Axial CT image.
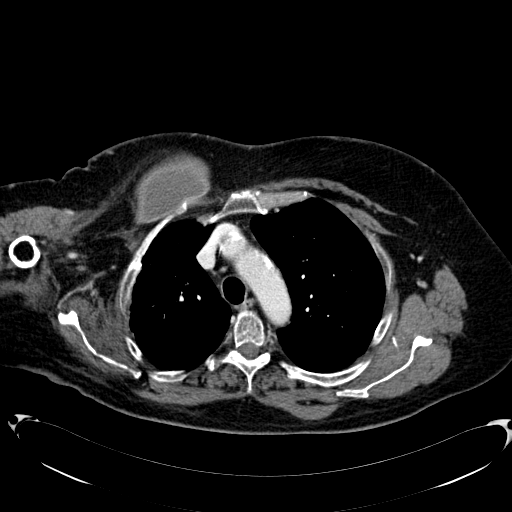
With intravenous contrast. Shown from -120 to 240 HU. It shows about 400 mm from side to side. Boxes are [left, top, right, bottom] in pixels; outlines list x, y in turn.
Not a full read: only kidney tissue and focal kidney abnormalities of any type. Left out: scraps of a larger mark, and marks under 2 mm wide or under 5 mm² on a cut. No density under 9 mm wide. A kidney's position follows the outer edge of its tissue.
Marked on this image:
No kidney is on this slice, which lies roughly 20 cm above the level of the kidneys.